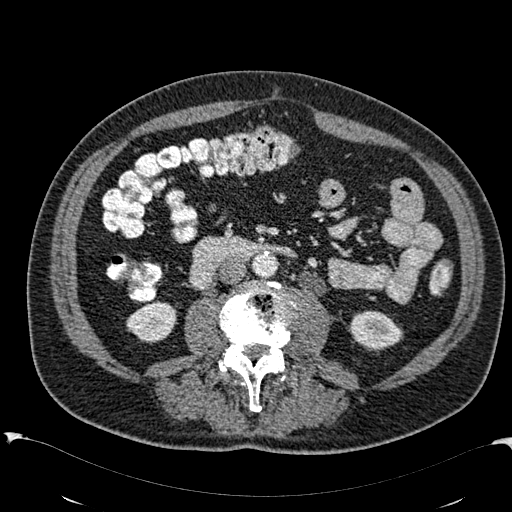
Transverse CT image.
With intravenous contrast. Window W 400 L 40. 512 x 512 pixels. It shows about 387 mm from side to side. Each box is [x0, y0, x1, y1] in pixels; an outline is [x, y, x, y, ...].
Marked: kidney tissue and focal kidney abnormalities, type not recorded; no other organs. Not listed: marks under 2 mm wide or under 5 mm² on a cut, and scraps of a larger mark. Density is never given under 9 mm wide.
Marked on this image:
Right kidney [125, 300, 178, 343]; the slice crosses its lower pole. The left renal parenchyma is at [349, 309, 404, 351], at the level of its lower pole.
No focal abnormality is marked in either kidney on this image.